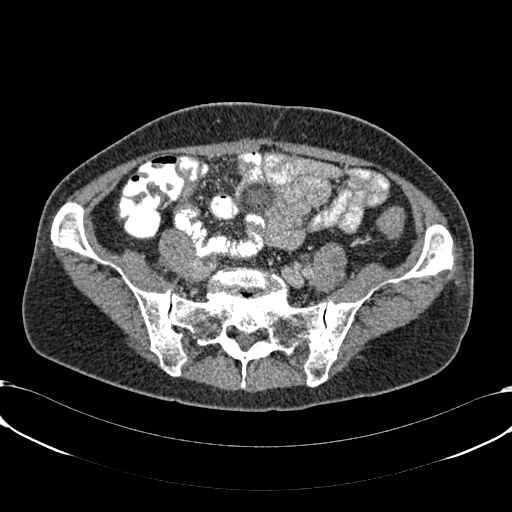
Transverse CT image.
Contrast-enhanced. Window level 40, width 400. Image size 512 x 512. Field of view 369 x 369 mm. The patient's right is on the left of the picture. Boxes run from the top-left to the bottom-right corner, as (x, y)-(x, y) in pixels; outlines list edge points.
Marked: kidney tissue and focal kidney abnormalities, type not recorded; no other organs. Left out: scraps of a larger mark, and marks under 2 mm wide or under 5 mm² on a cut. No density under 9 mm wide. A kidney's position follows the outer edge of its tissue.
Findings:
The slice lies below the level of the kidneys, by about 7 cm; no kidney tissue is cut.